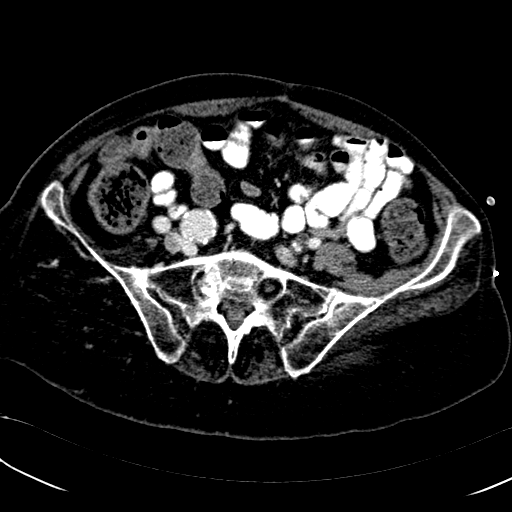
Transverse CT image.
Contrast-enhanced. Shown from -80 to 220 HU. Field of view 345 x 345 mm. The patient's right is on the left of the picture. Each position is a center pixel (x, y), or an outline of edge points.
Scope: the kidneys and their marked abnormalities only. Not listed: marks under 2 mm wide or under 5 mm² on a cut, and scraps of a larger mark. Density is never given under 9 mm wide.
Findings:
The slice lies below the level of the kidney, by roughly 8 cm; no kidney tissue is cut.